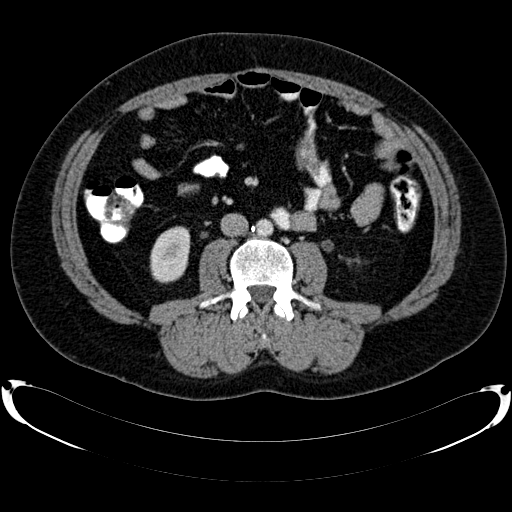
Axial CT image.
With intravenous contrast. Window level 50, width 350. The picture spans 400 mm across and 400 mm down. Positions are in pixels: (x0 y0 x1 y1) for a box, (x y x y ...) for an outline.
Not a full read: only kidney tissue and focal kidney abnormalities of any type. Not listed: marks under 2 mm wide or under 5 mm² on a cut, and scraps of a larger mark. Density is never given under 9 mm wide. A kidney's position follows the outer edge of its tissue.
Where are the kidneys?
The right renal parenchyma is at (149 225 193 285); the slice crosses its lower pole. This cut lies at the very end of the left kidney.
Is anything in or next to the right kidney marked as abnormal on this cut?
No. The right kidney shows no marked lesion here.
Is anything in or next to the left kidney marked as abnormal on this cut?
No.